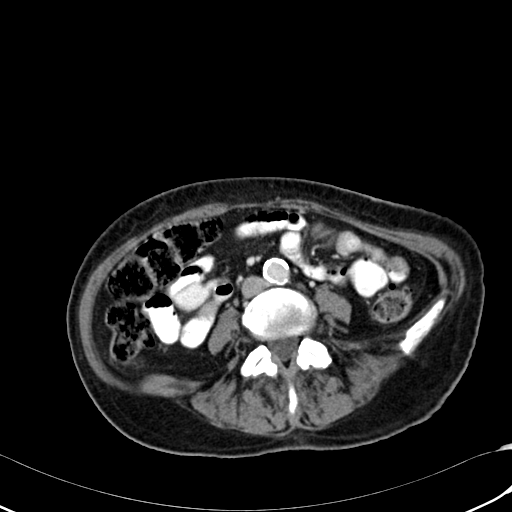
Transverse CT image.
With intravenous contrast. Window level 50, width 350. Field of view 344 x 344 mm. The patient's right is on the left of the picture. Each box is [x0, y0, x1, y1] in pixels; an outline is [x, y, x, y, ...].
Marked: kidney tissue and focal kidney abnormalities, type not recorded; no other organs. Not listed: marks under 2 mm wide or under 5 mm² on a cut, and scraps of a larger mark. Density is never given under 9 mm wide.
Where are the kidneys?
This slice is less than 3 cm below the level of the kidneys and shows no kidney.
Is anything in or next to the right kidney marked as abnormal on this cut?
No.
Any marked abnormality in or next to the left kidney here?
No.